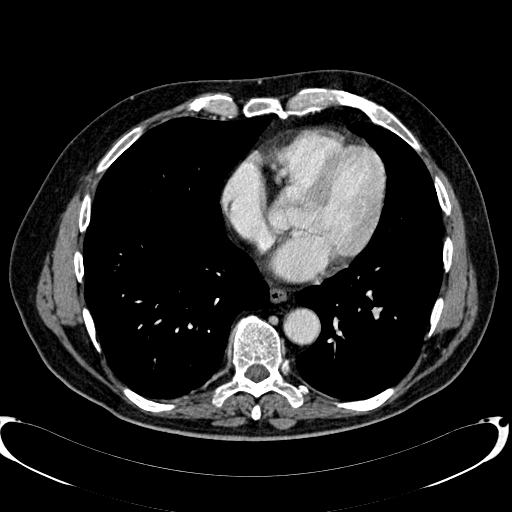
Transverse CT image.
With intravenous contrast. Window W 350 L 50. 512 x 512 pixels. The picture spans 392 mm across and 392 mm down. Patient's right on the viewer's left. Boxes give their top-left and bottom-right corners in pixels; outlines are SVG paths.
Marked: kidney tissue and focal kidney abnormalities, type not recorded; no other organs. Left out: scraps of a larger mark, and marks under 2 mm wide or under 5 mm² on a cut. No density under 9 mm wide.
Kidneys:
The slice lies above the level of the kidneys, by roughly 9 cm; no kidney tissue is cut.